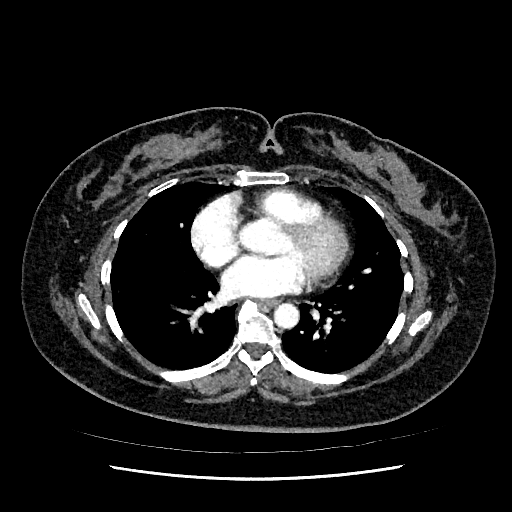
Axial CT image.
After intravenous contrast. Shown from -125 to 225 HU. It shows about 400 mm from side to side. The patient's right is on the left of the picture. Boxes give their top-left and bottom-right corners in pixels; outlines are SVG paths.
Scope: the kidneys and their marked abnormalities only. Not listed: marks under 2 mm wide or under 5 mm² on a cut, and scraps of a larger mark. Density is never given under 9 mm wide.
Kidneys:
No kidney is on this slice, which lies about 10 cm above the level of the kidneys.